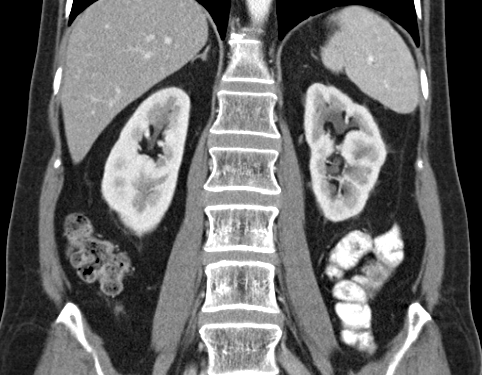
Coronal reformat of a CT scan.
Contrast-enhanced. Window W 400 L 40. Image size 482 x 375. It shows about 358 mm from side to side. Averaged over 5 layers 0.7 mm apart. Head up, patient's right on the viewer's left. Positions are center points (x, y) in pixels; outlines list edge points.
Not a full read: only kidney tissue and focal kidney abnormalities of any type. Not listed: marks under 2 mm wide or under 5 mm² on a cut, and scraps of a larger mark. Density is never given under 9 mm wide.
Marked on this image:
Right kidney tissue: outline (166, 87) (180, 87) (189, 96) (190, 115) (186, 133) (185, 147) (178, 170) (176, 186) (169, 207) (156, 227) (146, 233) (138, 234) (124, 223) (119, 214) (111, 208) (104, 198) (102, 192) (102, 181) (104, 176) (105, 164) (116, 142) (119, 139) (121, 132) (132, 115) (152, 94). Left kidney tissue: outline (316, 82) (334, 86) (347, 95) (355, 103) (363, 105) (367, 108) (377, 124) (381, 137) (386, 145) (386, 160) (380, 170) (376, 184) (369, 194) (363, 210) (358, 216) (343, 221) (332, 221) (325, 217) (315, 198) (311, 183) (311, 152) (306, 140) (305, 111) (307, 91) (310, 86).
No focal abnormality is marked in either kidney on this image.